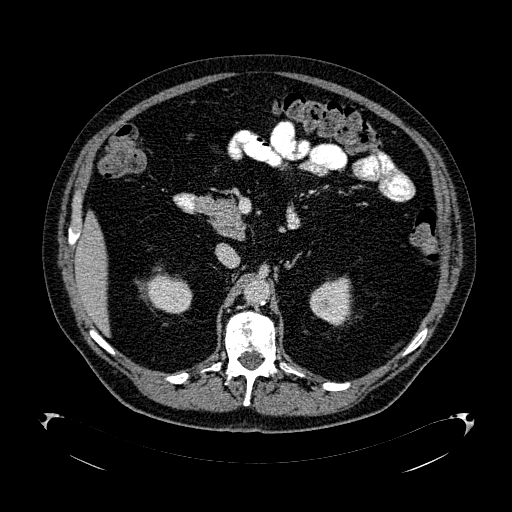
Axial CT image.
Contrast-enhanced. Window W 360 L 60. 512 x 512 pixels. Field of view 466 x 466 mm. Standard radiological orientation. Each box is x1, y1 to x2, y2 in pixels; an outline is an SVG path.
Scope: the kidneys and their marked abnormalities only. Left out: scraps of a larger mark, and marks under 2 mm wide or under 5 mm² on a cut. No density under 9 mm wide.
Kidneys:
Right kidney tissue: outline M156 276H165L172 280H182L189 287L191 292V303L187 310L181 313H171L158 308L151 302L148 296L147 285L148 282Z. Left kidney tissue: outline M339 278H348L350 280V288L348 292L351 300V308L343 323L332 324L321 319L312 311L310 298L315 289L330 281Z.
No focal abnormality is marked in either kidney on this image.